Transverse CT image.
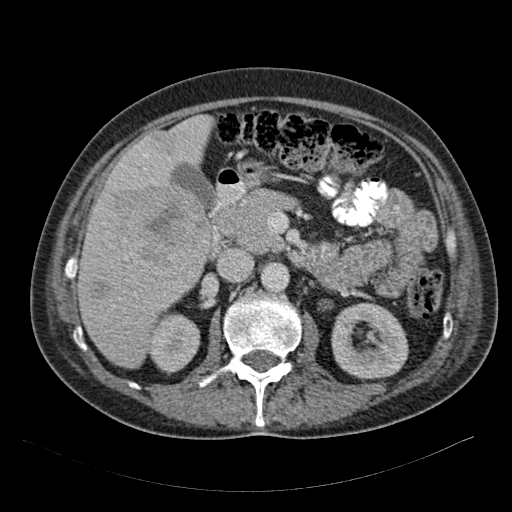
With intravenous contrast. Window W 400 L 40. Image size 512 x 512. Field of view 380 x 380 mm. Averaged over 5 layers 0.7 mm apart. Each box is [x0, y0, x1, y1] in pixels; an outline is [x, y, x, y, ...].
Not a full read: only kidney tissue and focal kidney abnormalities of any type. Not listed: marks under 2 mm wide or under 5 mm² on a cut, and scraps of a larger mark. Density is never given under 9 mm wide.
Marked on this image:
The right renal parenchyma is at [149, 313, 201, 373]; the slice crosses its upper third. Left kidney [330, 301, 410, 381].
No focal abnormality is recorded in either kidney on this cut.